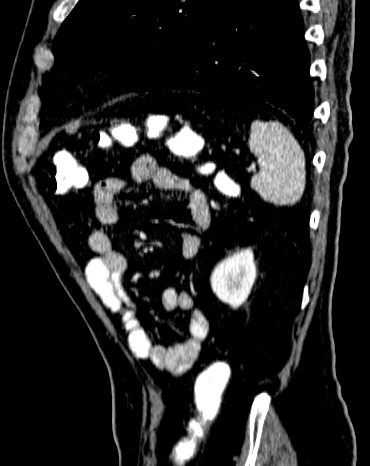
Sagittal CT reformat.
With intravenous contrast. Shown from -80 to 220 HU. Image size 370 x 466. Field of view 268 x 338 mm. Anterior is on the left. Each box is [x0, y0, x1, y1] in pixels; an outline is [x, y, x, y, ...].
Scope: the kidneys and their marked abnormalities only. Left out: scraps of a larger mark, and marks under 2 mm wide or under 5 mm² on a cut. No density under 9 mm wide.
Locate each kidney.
Left kidney [210, 248, 258, 308].
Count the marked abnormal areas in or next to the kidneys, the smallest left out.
None.
No lesion is recorded in the left kidney on this cut.